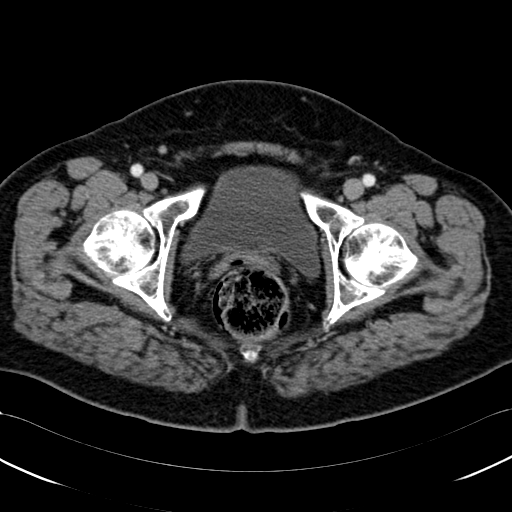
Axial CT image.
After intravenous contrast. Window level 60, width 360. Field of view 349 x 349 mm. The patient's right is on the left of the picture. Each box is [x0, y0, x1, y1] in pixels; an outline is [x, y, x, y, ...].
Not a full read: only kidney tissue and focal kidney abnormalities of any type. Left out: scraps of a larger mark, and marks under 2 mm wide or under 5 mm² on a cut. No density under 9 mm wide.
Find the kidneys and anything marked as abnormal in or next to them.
The slice lies below the level of the kidneys, by about 16 cm; no kidney tissue is cut.